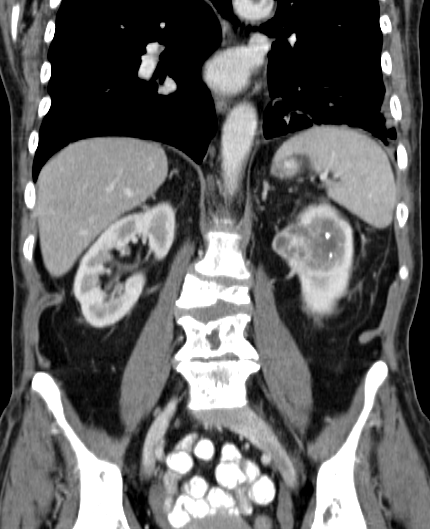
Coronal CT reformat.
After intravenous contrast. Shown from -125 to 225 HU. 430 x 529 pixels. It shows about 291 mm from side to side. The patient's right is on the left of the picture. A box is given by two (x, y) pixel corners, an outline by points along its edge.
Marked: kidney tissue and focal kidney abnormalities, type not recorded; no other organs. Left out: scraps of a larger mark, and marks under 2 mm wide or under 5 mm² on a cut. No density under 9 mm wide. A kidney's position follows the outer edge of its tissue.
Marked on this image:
Right kidney tissue: (72, 202)-(177, 330). Left kidney tissue: outline (320, 205) (329, 205) (332, 207) (349, 228) (353, 240) (353, 258) (350, 281) (346, 294) (337, 302) (332, 312) (326, 313) (324, 315) (314, 315) (310, 313) (305, 307) (301, 291) (300, 279) (286, 260) (290, 258) (312, 258) (316, 261) (311, 262) (310, 263) (312, 264) (318, 266) (325, 266) (331, 262) (331, 259) (336, 258) (343, 249) (339, 242) (345, 238) (343, 236) (344, 234) (339, 230) (332, 228) (329, 225) (321, 227) (288, 225) (296, 217) (300, 216) (311, 206).
Abnormality of the left kidney, medial part, 50 by 30 mm, outline (325, 225) (330, 225) (340, 230) (344, 233) (343, 235) (345, 238) (339, 243) (343, 250) (337, 258) (332, 259) (330, 261) (331, 263) (329, 265) (312, 265) (310, 262) (317, 261) (318, 260) (311, 258) (283, 259) (278, 253) (272, 249) (272, 242) (276, 233) (281, 232) (284, 228) (288, 226) (319, 227); about 70 HU inside, lower than the kidney tissue beside it (about 130 HU).
No focal abnormality is marked in the right kidney on this image.